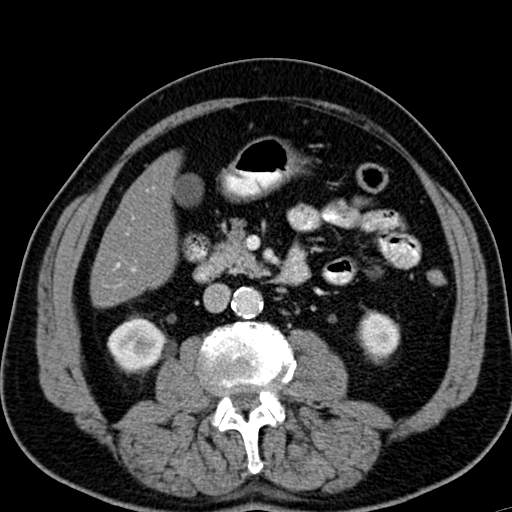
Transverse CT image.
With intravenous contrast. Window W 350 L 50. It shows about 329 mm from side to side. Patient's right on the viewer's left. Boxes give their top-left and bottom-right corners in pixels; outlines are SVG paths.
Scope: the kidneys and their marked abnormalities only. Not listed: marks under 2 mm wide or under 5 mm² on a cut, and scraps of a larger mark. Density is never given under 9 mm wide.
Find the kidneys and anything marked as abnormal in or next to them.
Right kidney tissue: x1=106 y1=317 x2=169 y2=372, at the level of its lower third. Left kidney x1=359 y1=312 x2=400 y2=363, at the level of its lower third.
Focal lesion of the right kidney, at x1=136 y1=337 x2=148 y2=348; only its edge is cut here. Focal lesion of the right kidney, medial part, 15 mm, at x1=161 y1=340 x2=178 y2=364; mean about 0 HU, close to water in density, darker than the nearby kidney tissue (about 150 HU).